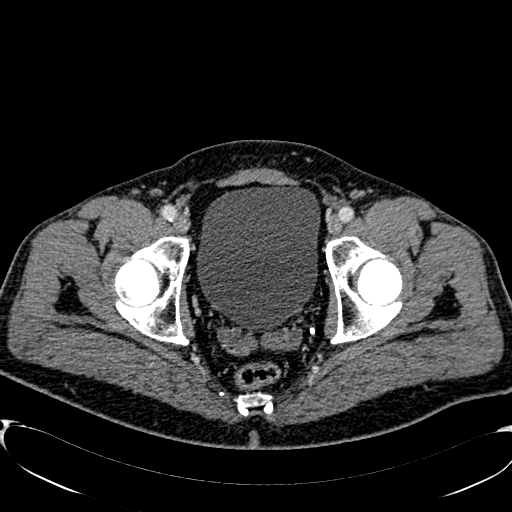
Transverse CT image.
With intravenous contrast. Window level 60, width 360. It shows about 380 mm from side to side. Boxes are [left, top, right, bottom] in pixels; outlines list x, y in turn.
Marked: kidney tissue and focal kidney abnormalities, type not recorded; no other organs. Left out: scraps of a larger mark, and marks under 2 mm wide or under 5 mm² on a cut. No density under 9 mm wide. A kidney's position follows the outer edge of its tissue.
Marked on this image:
This slice is about 17 cm below the level of the kidney and shows no kidney.